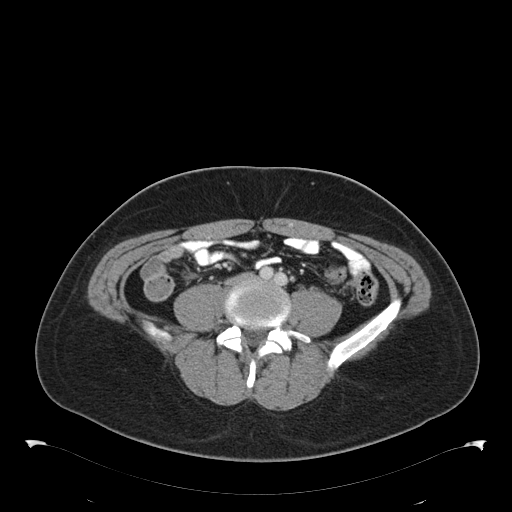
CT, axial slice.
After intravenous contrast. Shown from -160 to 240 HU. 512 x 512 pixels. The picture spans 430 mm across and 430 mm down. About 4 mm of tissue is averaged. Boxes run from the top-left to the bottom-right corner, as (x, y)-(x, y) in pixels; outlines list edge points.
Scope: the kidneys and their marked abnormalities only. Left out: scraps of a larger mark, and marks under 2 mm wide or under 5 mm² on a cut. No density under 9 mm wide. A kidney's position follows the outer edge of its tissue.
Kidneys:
This slice is roughly 5 cm below the level of the kidneys and shows no kidney.